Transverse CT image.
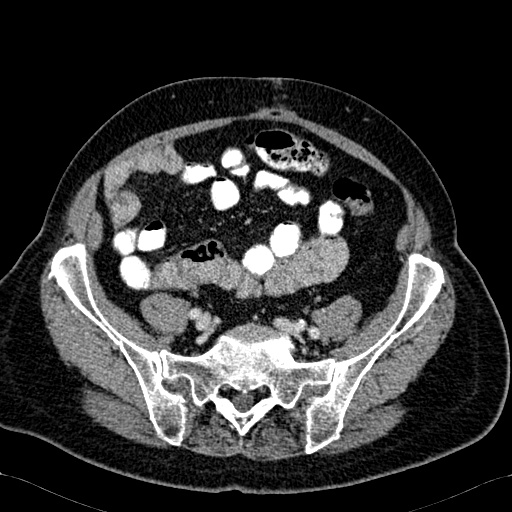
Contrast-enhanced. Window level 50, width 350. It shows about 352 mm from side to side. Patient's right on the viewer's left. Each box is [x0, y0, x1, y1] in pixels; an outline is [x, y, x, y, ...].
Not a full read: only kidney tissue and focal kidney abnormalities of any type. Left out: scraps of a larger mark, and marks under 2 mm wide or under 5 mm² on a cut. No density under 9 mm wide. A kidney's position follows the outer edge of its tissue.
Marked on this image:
This slice is roughly 6 cm below the level of the kidney and shows no kidney.